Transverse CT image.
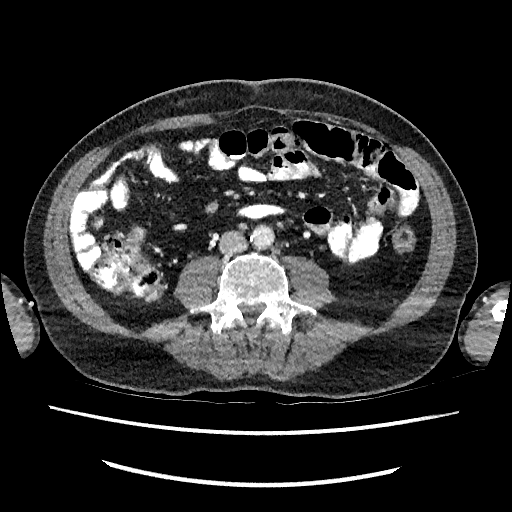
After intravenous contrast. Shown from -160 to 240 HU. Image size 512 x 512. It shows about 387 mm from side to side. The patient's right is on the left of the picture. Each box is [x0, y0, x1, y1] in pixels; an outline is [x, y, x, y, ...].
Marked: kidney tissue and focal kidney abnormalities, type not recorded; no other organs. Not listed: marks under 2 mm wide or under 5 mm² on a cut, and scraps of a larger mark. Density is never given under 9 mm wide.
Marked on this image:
No kidney is on this slice, which lies less than 3 cm below the level of the kidney.